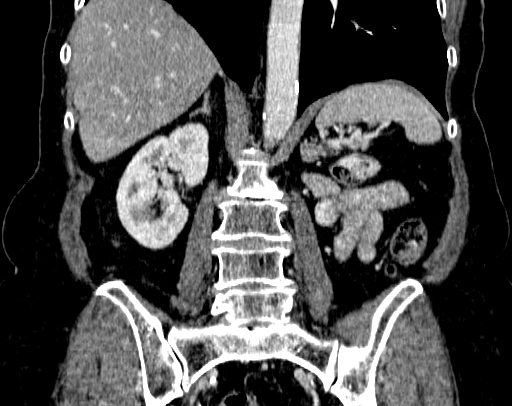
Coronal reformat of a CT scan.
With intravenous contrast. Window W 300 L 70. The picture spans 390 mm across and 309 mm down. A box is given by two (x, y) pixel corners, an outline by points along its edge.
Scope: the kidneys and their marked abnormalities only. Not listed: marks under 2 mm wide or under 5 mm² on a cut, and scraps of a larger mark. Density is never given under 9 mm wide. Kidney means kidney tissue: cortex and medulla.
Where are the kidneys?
The right renal parenchyma is at (114, 124)-(210, 252). There is no left kidney.
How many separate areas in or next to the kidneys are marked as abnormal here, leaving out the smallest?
None.
The right kidney shows no marked abnormality here.